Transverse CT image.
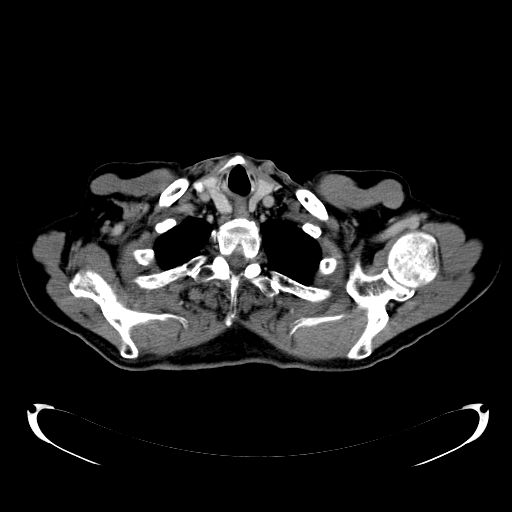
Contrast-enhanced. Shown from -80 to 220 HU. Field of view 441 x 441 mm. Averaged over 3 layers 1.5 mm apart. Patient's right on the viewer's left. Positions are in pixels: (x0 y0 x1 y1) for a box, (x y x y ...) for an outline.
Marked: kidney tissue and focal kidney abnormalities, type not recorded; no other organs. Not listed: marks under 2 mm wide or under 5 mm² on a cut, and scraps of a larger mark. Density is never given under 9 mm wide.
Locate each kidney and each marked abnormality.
This slice is roughly 25 cm above the level of the kidneys and shows no kidney.